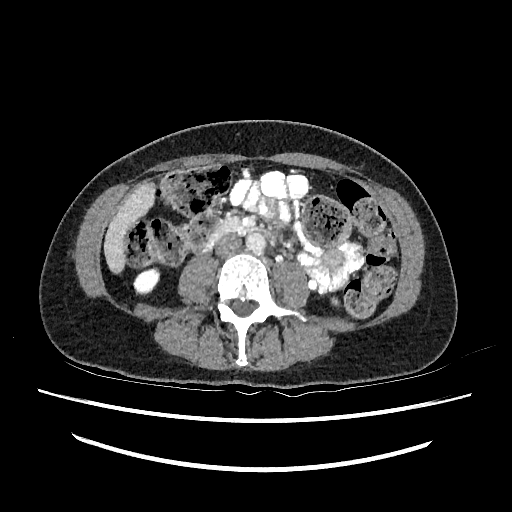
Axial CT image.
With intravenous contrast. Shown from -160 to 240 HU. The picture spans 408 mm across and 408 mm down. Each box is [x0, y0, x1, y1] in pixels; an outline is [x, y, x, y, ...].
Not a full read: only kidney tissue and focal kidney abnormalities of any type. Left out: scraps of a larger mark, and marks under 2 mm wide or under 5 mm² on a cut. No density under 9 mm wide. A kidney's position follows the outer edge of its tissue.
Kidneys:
Right kidney [132, 267, 161, 296], cut through its lower pole. Left kidney [330, 297, 341, 307].
No focal abnormality is marked in either kidney on this image.